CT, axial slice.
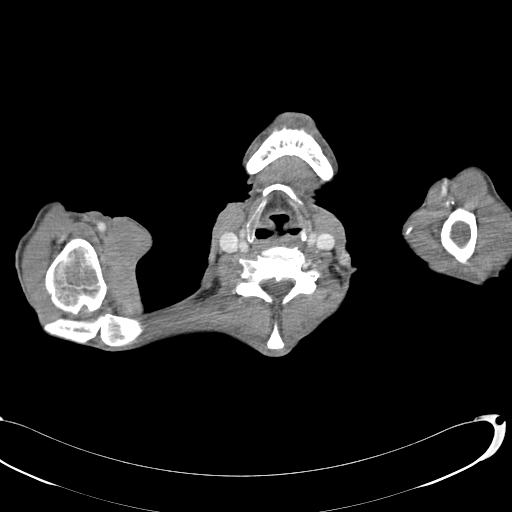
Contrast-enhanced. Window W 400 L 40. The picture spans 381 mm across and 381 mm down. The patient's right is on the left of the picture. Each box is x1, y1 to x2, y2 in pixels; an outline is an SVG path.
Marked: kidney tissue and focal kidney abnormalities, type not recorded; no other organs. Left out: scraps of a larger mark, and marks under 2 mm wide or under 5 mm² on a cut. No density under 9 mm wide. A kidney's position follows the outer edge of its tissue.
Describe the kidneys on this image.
No kidney is on this slice, which lies about 36 cm above the level of the kidney.